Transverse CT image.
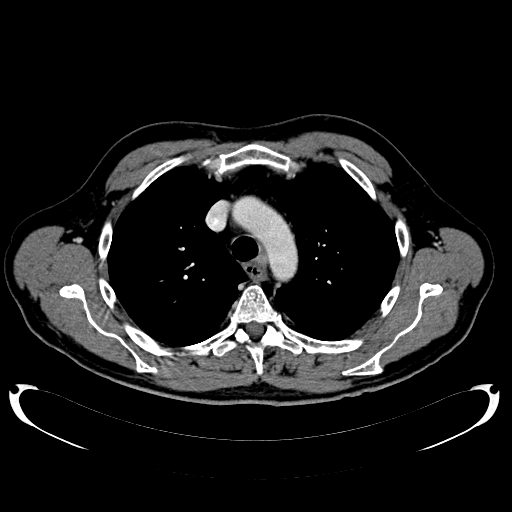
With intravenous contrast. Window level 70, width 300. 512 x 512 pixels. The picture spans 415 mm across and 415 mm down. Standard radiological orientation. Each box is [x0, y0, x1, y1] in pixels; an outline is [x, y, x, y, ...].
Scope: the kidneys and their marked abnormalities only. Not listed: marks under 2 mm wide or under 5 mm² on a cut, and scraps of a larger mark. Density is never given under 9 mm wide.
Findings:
No kidney is on this slice, which lies roughly 18 cm above the level of the kidneys.